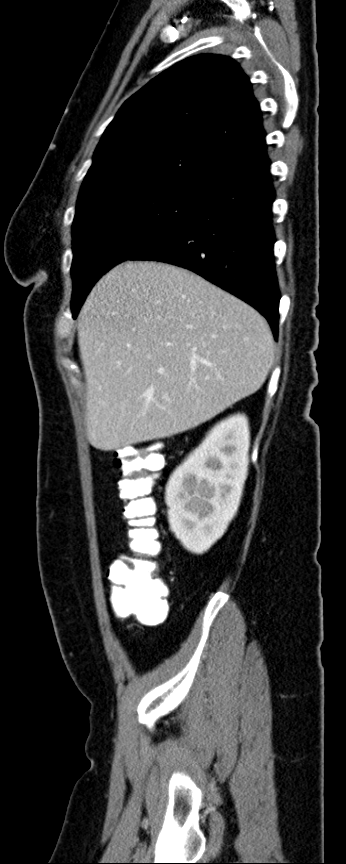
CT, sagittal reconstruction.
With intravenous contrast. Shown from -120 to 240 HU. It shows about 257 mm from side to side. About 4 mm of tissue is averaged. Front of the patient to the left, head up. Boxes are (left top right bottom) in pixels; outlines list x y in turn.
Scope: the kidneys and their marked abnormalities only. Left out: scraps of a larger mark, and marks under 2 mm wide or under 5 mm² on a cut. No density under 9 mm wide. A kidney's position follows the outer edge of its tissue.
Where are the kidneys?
Right kidney tissue: (162 412 252 555).
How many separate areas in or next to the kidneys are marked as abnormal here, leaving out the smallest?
None.
No focal abnormality is recorded in the right kidney on this cut.